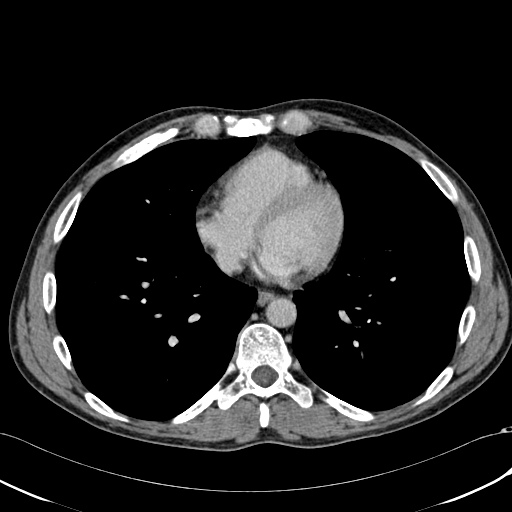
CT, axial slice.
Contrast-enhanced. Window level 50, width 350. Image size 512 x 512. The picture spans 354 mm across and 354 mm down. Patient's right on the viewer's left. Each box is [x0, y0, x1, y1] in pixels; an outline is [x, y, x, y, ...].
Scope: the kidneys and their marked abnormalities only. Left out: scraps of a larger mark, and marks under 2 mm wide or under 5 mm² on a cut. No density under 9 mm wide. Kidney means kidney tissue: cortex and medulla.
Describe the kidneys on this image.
No kidney is on this slice, which lies roughly 10 cm above the level of the kidneys.